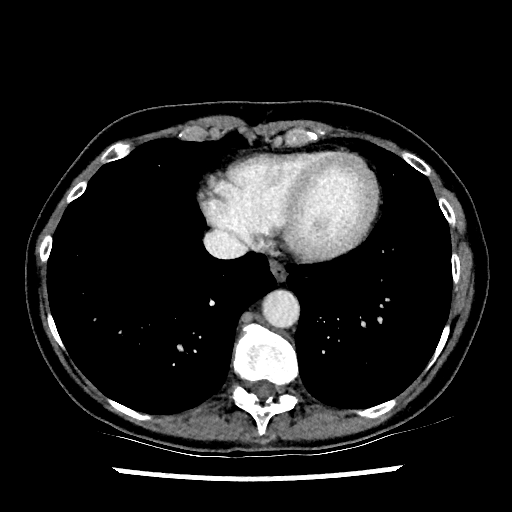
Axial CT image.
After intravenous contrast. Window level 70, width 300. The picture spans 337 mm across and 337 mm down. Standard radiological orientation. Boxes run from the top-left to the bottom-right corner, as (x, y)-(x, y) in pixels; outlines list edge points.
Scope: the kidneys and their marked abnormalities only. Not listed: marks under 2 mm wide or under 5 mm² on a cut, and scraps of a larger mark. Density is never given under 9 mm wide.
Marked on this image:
The slice lies above the level of the kidneys, by roughly 5 cm; no kidney tissue is cut.